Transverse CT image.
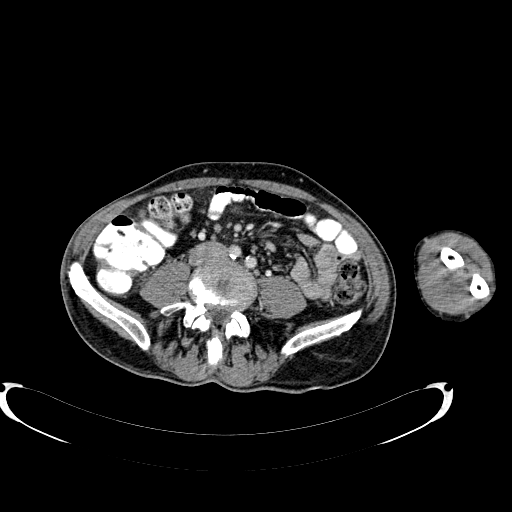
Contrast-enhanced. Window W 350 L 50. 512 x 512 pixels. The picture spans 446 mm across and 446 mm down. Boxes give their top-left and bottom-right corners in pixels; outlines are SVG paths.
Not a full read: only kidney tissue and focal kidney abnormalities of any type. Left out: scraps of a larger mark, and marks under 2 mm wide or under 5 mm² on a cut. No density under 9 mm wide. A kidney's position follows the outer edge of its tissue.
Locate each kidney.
The slice lies below the level of the kidneys, by less than 3 cm; no kidney tissue is cut.
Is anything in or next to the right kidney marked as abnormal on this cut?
No.
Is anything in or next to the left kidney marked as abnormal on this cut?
No.